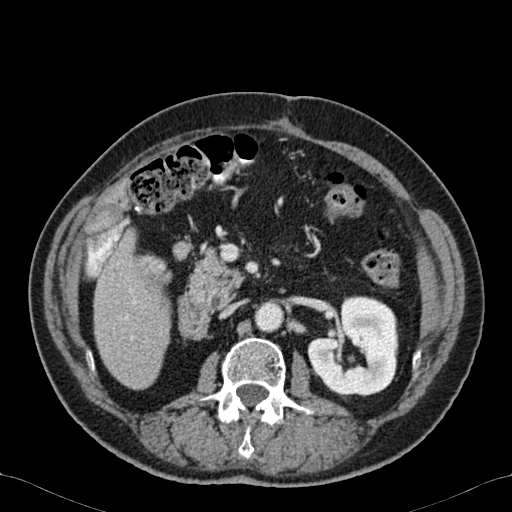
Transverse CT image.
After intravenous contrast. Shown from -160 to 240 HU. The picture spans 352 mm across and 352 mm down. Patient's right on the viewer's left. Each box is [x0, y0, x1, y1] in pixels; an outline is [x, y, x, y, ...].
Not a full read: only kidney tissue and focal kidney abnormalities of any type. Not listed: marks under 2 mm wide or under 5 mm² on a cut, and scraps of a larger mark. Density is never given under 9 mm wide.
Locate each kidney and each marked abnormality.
There is no right kidney. Left kidney tissue: outline [356, 296, 369, 297, 383, 303, 389, 308, 395, 317, 397, 328, 395, 375, 391, 383, 389, 381, 381, 390, 382, 391, 378, 391, 368, 396, 355, 394, 339, 394, 332, 391, 315, 373, 308, 356, 308, 347, 310, 346, 310, 343, 313, 340, 319, 338, 336, 338, 338, 339, 338, 347, 333, 351, 332, 357, 336, 360, 341, 369, 345, 373, 362, 368, 367, 364, 366, 357, 358, 348, 356, 348, 354, 343, 349, 339, 344, 331, 343, 325, 343, 305, 348, 298].
Left renal abnormality, at [358, 335, 364, 342]; under 5 mm on this cut.